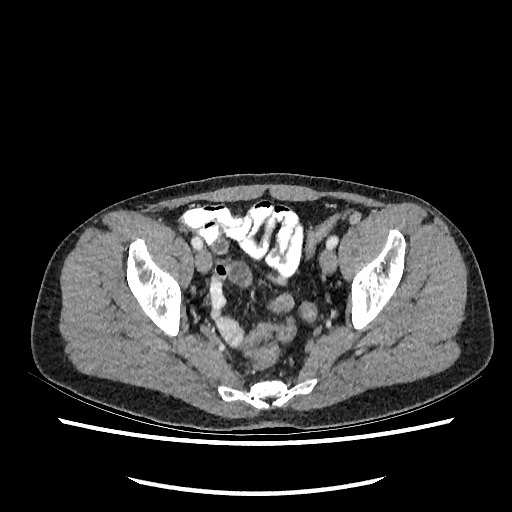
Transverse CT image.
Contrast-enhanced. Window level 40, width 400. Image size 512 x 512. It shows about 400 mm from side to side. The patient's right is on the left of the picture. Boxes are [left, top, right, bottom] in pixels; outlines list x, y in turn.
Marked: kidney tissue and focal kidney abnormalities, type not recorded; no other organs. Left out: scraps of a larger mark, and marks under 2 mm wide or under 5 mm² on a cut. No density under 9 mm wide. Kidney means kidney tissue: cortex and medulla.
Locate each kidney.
This slice is about 14 cm below the level of the kidneys and shows no kidney.
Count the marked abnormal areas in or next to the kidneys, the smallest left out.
None.